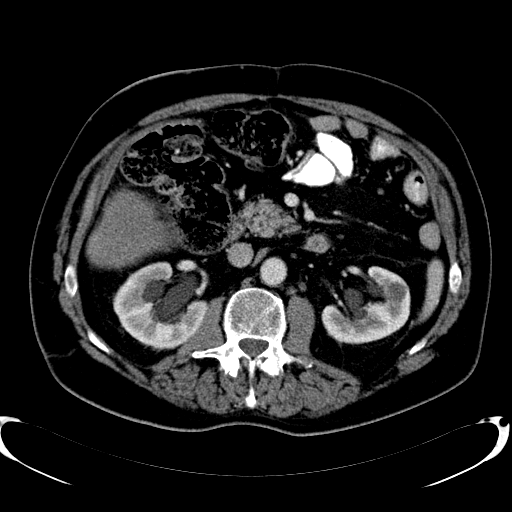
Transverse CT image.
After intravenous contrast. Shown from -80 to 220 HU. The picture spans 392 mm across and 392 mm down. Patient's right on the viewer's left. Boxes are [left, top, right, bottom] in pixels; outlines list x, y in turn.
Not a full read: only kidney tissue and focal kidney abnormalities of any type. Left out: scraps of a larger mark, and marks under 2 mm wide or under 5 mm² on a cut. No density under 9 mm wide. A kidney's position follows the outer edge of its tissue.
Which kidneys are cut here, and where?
The right renal parenchyma is at [112, 261, 208, 351]. Left kidney tissue: outline [371, 266, 380, 266, 381, 268, 387, 269, 390, 272, 397, 274, 409, 286, 408, 288, 400, 282, 395, 281, 390, 283, 385, 290, 388, 298, 391, 301, 395, 302, 402, 301, 405, 295, 407, 294, 407, 290, 410, 291, 410, 312, 408, 320, 396, 332, 390, 334, 387, 337, 381, 338, 380, 340, 363, 342, 362, 344, 351, 344, 350, 342, 337, 341, 335, 338, 330, 336, 323, 323, 323, 311, 325, 307, 337, 307, 338, 310, 344, 313, 346, 316, 349, 316, 351, 319, 353, 319, 354, 317, 363, 316, 363, 308, 368, 304, 382, 303, 384, 301, 384, 297, 381, 294, 380, 288, 368, 276, 368, 268, 370, 268], at the level of its interpolar region.
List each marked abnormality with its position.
Focal abnormality of the left kidney, anterolateral part, 17 x 16 mm, at [384, 280, 408, 303]; attenuation near 35 HU, hypodense to the adjacent parenchyma (100 HU).
No focal abnormality is recorded in the right kidney on this cut.